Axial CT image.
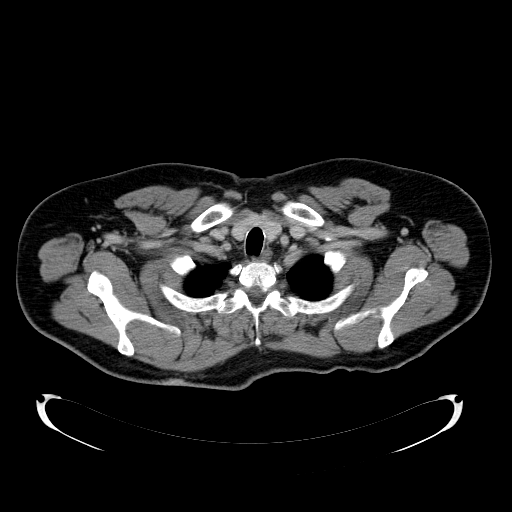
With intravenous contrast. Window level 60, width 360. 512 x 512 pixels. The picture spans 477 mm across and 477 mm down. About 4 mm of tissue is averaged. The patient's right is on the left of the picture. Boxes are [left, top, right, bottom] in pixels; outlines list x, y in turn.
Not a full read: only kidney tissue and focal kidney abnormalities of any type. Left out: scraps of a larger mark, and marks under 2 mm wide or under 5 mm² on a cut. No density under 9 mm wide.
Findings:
This slice is about 24 cm above the level of the kidneys and shows no kidney.